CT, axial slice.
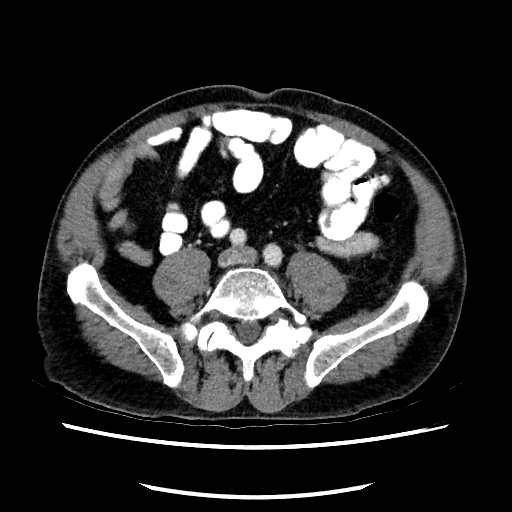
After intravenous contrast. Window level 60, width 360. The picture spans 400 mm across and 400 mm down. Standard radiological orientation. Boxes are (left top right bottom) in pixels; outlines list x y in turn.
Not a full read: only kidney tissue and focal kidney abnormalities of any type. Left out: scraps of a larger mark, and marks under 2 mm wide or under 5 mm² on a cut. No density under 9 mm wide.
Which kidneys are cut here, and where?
The slice lies below the level of the kidneys, by about 5 cm; no kidney tissue is cut.
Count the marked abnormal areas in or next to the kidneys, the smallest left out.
None.